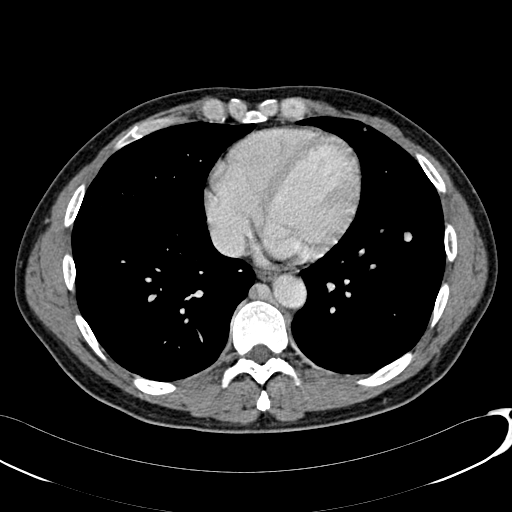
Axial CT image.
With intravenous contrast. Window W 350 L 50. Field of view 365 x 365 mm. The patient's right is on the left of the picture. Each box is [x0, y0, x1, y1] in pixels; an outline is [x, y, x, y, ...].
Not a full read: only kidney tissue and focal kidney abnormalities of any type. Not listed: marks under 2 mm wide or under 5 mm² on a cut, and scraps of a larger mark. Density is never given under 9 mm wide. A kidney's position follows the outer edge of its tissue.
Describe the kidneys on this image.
This slice is roughly 9 cm above the level of the kidneys and shows no kidney.